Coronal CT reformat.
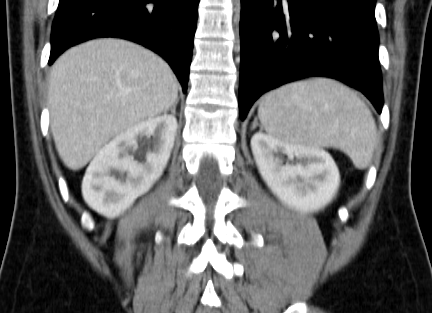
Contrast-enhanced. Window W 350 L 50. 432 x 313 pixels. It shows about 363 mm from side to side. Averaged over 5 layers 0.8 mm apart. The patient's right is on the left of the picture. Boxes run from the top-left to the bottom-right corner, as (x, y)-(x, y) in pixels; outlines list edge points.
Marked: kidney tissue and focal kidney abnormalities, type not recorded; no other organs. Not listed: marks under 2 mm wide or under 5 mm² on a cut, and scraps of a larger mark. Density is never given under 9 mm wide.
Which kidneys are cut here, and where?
Right kidney tissue: outline (160, 116) (174, 116) (176, 119) (175, 140) (163, 173) (159, 179) (154, 183) (150, 190) (143, 196) (139, 197) (124, 213) (118, 217) (108, 219) (93, 209) (83, 197) (82, 182) (86, 171) (95, 155) (110, 141) (112, 141) (128, 129) (150, 118) (158, 118). Left kidney tissue: outline (257, 132) (263, 132) (273, 139) (280, 140) (282, 143) (288, 143) (291, 145) (299, 146) (308, 146) (325, 150) (332, 157) (337, 165) (340, 176) (338, 192) (332, 202) (315, 213) (303, 213) (283, 205) (266, 185) (257, 168) (251, 147) (252, 136).
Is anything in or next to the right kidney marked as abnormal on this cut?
No. No focal abnormality is marked in the right kidney on this image.
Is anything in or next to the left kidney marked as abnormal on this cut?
No. The left kidney shows no marked focal abnormality here.